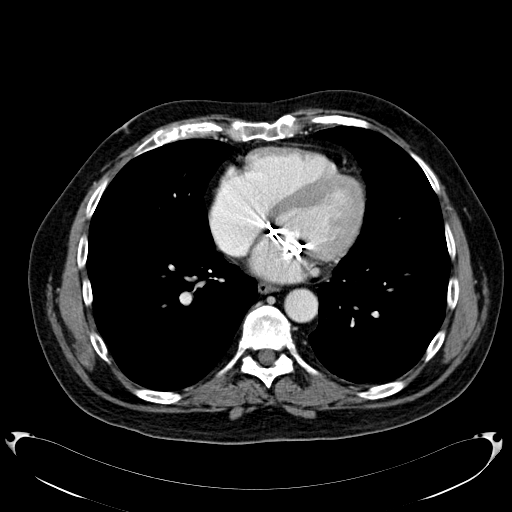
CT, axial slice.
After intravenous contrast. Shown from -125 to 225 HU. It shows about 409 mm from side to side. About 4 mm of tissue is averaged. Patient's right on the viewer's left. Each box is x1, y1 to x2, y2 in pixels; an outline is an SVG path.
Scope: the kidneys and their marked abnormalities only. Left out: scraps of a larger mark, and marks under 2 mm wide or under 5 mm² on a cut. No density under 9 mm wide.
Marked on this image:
The slice lies above the level of the kidneys, by roughly 7 cm; no kidney tissue is cut.